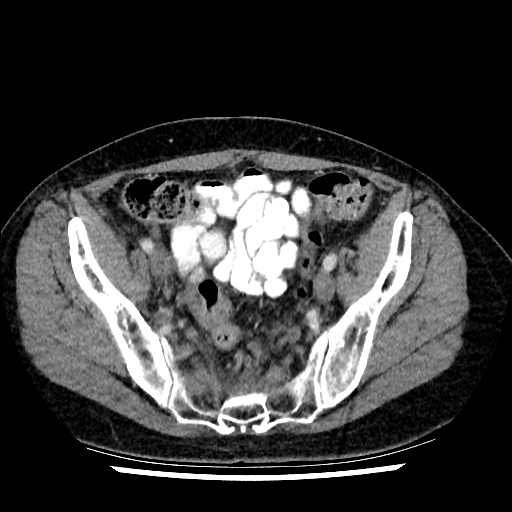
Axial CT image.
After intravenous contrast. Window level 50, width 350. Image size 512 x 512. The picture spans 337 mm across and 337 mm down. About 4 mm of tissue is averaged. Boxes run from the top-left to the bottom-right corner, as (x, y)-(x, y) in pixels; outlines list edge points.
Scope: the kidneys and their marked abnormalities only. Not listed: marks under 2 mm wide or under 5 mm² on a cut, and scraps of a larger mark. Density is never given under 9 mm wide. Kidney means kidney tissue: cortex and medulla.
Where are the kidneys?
The slice lies below the level of the kidneys, by roughly 11 cm; no kidney tissue is cut.
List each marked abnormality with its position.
None.